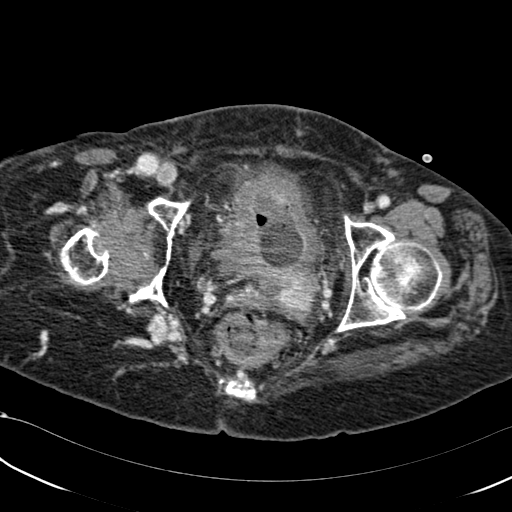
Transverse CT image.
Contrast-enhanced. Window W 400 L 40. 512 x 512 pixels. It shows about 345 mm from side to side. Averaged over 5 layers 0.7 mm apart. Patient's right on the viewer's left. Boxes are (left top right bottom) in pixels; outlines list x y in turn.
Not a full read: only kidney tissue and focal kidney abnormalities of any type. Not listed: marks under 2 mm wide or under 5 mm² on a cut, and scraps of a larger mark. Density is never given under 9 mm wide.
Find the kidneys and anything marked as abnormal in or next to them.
The slice lies below the level of the kidney, by roughly 17 cm; no kidney tissue is cut.